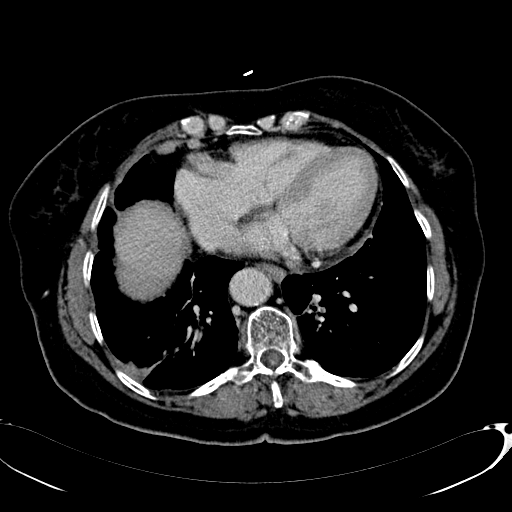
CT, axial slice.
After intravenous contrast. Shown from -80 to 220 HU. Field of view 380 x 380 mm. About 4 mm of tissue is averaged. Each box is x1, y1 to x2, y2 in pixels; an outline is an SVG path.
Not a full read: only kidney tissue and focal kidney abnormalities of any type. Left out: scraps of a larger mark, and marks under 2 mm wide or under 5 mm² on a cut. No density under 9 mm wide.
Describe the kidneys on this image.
This slice is roughly 8 cm above the level of the kidneys and shows no kidney.